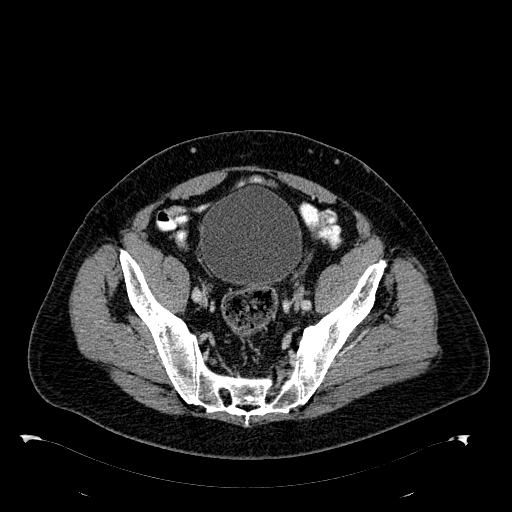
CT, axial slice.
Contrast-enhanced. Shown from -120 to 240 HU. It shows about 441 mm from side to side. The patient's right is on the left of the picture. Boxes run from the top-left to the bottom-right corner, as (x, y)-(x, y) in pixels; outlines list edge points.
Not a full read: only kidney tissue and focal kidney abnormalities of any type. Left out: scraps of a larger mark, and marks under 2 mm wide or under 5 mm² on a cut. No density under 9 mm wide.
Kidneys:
The slice lies below the level of the kidneys, by roughly 12 cm; no kidney tissue is cut.